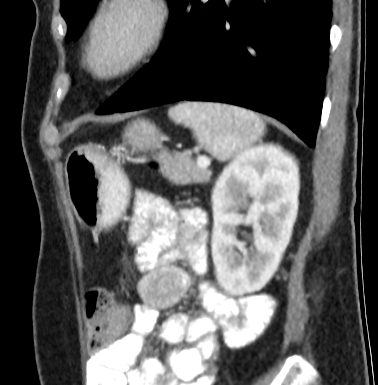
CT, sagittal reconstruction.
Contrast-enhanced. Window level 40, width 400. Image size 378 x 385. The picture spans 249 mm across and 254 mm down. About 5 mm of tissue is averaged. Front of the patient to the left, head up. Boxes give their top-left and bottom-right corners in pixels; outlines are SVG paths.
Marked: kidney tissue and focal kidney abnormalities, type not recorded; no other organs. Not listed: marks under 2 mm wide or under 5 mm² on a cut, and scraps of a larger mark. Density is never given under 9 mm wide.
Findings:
Left kidney tissue: x1=210 y1=142 x2=302 y2=297.
No focal abnormality is marked in the left kidney on this image.